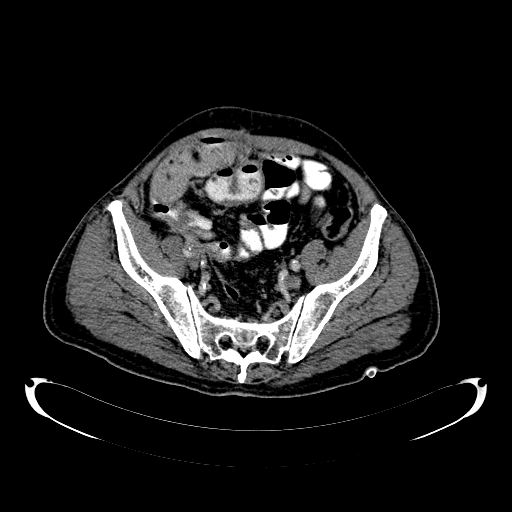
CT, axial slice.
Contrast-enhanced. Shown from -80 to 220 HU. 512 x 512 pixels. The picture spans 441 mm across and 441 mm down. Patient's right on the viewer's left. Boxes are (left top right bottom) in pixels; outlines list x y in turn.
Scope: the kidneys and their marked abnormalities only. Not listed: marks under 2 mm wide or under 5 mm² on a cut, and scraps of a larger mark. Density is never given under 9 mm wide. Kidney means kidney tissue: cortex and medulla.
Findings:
This slice is roughly 6 cm below the level of the kidneys and shows no kidney.